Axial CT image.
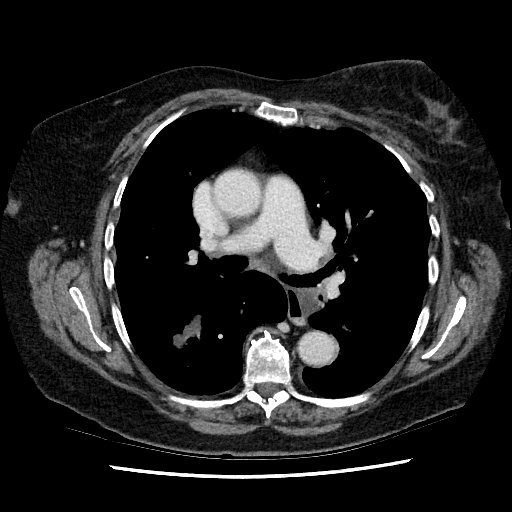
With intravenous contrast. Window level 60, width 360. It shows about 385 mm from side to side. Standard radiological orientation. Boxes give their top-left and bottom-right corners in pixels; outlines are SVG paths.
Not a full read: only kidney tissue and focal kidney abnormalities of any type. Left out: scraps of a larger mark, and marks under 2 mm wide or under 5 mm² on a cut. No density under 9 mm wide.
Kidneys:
The slice lies above the level of the kidneys, by about 10 cm; no kidney tissue is cut.